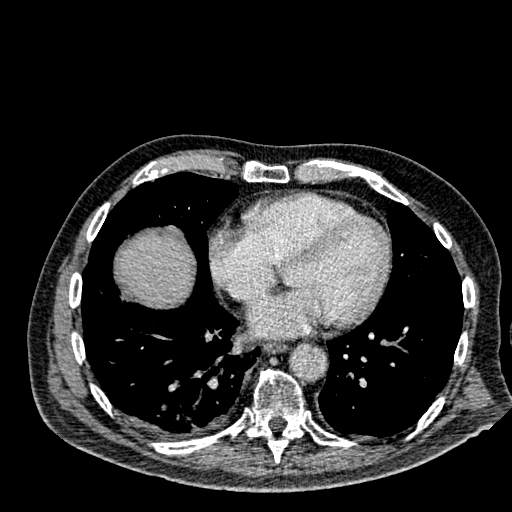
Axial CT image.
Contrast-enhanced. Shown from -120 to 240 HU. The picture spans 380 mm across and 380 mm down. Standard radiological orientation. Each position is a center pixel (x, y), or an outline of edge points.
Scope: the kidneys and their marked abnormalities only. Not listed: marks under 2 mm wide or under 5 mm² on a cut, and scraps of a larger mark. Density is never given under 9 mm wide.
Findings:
This slice is roughly 10 cm above the level of the kidney and shows no kidney.